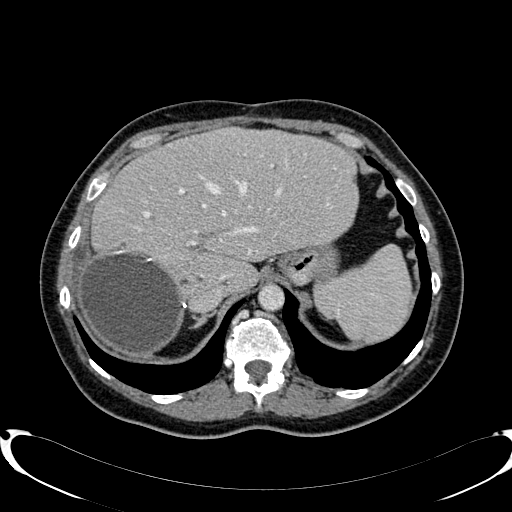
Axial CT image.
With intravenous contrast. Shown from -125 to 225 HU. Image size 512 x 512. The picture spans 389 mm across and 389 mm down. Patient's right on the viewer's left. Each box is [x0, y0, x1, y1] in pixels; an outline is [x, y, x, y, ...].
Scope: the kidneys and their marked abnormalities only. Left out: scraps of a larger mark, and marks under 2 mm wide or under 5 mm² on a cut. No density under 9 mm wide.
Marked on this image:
No kidney is on this slice, which lies less than 3 cm above the level of the kidneys.